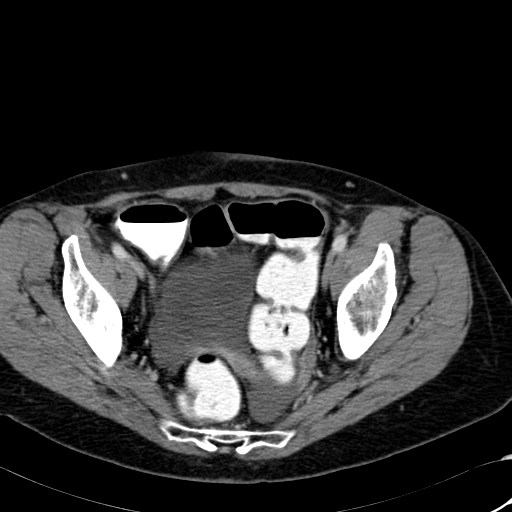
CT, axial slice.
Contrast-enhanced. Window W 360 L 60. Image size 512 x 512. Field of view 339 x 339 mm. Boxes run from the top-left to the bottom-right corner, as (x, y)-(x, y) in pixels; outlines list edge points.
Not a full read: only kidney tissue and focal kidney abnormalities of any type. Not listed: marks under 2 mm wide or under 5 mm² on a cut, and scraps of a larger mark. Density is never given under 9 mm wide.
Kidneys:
The slice lies below the level of the kidney, by roughly 13 cm; no kidney tissue is cut.